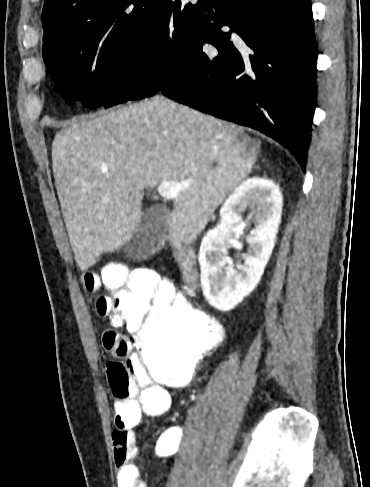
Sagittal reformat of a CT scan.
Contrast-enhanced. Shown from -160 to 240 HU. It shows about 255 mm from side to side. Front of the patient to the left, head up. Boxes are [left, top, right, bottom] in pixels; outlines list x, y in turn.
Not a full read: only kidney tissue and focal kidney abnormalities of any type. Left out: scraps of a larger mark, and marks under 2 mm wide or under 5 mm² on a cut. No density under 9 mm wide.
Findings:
Right kidney tissue: outline [254, 176, 263, 176, 273, 181, 280, 189, 282, 194, 282, 214, 280, 222, 278, 224, 276, 243, 273, 247, 270, 258, 265, 265, 260, 279, 252, 291, 242, 298, 231, 310, 216, 310, 206, 302, 203, 296, 202, 286, 200, 284, 200, 246, 204, 236, 210, 230, 218, 225, 220, 221, 220, 207, 225, 202, 228, 195, 240, 183].